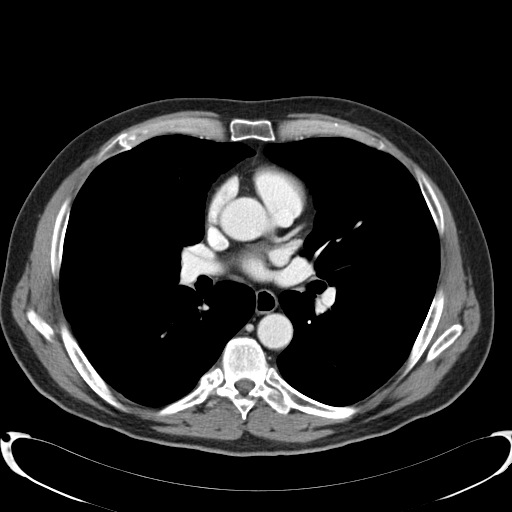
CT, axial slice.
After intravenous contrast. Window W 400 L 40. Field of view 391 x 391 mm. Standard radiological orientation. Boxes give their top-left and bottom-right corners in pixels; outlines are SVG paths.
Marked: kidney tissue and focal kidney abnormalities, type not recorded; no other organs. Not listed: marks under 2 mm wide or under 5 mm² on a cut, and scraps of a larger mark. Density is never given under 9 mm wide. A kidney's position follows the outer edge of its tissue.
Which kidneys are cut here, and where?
No kidney is on this slice, which lies roughly 16 cm above the level of the kidney.
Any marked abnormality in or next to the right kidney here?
No.
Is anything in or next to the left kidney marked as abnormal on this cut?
No.